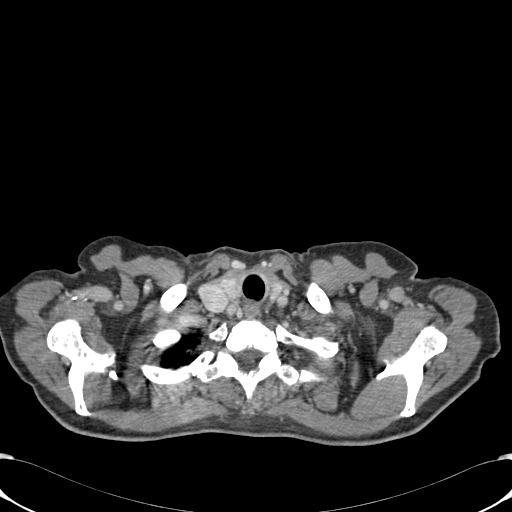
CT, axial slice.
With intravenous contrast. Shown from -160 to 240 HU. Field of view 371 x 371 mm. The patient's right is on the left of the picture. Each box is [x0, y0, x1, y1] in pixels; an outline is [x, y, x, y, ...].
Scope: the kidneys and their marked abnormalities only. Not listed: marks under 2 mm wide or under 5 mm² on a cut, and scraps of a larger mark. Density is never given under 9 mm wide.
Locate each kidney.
This slice is roughly 29 cm above the level of the kidneys and shows no kidney.
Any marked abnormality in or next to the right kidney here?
No.
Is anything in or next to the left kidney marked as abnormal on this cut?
No.